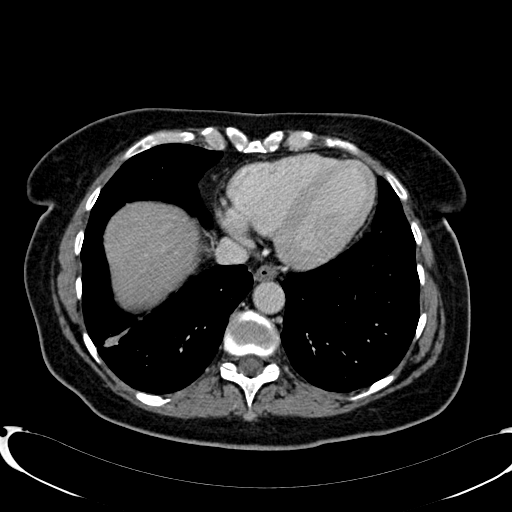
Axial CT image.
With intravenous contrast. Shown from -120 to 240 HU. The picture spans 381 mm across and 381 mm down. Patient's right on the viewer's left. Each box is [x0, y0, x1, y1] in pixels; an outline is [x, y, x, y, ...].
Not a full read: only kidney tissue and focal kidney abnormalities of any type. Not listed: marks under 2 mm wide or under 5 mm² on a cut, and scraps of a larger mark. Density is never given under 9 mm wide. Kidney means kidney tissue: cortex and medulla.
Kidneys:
This slice is about 6 cm above the level of the kidneys and shows no kidney.